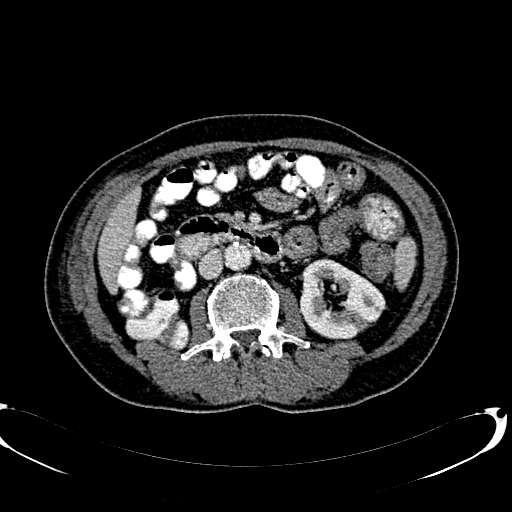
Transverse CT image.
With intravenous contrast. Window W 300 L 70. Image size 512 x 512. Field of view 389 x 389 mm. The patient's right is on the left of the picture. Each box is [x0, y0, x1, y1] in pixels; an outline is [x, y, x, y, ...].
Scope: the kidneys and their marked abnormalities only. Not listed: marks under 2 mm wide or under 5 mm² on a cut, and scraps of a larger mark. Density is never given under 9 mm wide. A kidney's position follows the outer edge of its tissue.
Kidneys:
The right kidney is absent. Left kidney tissue: outline [324, 259, 329, 259, 330, 261, 340, 263, 348, 270, 353, 271, 356, 274, 362, 276, 364, 279, 371, 283, 384, 297, 384, 303, 386, 305, 384, 306, 382, 315, 379, 319, 373, 322, 371, 325, 364, 319, 357, 319, 356, 327, 362, 332, 359, 333, 357, 336, 350, 338, 349, 340, 344, 340, 343, 338, 330, 338, 316, 332, 307, 324, 307, 322, 304, 319, 303, 313, 301, 312, 301, 295, 303, 294, 304, 287, 304, 271, 313, 262, 323, 261].
Abnormality of the left kidney, posterolateral part, 1.1 x 0.9 cm, at [355, 317, 370, 331]; about 65 HU inside, darker than the nearby kidney tissue (about 140 HU).
Left renal abnormality, at [374, 305, 380, 312]; smaller than 5 mm in this plane.